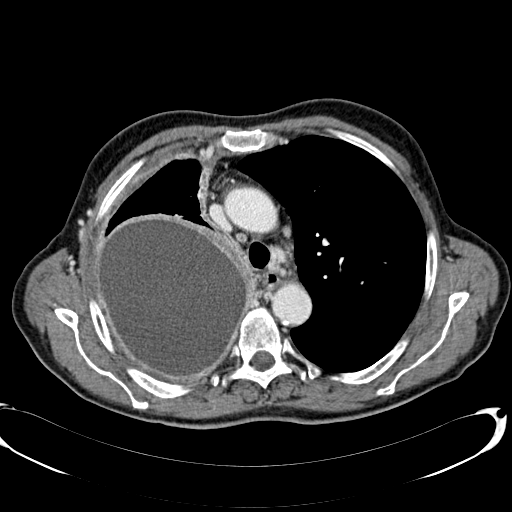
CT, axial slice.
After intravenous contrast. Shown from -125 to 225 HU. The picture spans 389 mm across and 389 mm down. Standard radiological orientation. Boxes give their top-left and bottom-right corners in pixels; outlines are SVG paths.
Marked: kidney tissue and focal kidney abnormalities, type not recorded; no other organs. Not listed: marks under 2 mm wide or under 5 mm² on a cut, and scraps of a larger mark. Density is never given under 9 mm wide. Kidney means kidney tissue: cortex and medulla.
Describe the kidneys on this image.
The slice lies above the level of the kidney, by roughly 19 cm; no kidney tissue is cut.